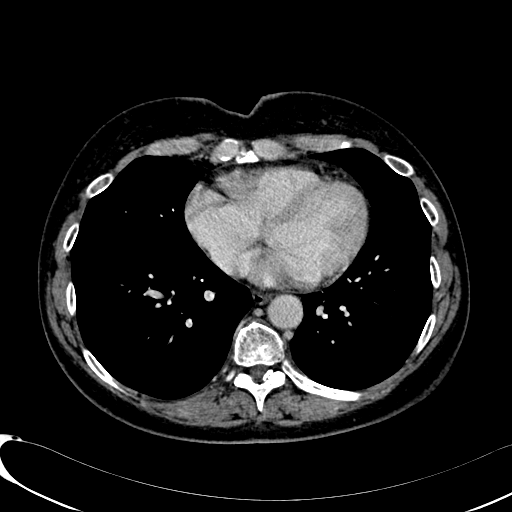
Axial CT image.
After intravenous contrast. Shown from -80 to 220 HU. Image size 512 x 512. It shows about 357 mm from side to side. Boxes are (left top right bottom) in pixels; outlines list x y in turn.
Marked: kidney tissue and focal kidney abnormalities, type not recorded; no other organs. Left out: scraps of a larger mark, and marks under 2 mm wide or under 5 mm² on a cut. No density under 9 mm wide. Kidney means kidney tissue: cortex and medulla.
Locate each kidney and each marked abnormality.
The slice lies above the level of the kidneys, by about 9 cm; no kidney tissue is cut.